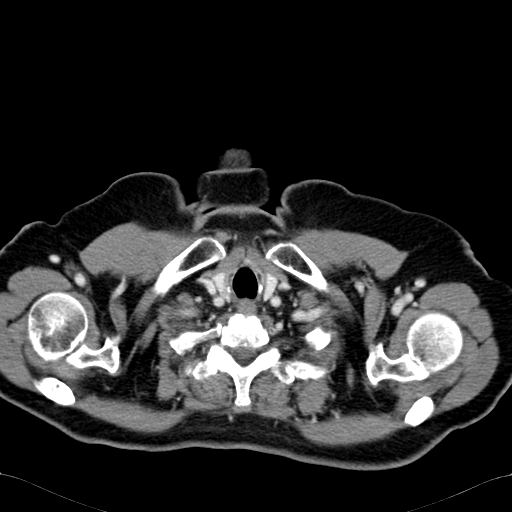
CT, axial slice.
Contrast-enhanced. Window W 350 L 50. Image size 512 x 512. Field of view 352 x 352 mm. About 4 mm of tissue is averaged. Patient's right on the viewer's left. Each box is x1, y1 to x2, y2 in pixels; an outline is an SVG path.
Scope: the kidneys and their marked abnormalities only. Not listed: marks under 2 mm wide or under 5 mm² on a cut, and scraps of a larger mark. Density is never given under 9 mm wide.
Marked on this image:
This slice is roughly 26 cm above the level of the kidney and shows no kidney.